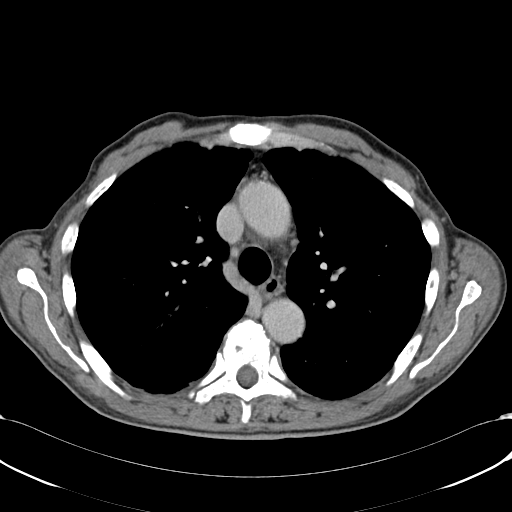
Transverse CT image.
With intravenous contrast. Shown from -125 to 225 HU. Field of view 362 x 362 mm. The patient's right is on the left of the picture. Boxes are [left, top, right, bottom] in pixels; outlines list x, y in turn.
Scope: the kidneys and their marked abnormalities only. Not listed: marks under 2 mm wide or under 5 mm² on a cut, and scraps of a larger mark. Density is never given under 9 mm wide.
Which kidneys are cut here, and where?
This slice is about 19 cm above the level of the kidneys and shows no kidney.
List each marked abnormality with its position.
None.